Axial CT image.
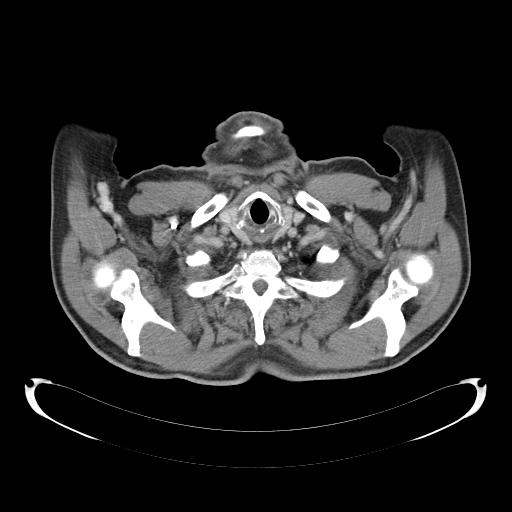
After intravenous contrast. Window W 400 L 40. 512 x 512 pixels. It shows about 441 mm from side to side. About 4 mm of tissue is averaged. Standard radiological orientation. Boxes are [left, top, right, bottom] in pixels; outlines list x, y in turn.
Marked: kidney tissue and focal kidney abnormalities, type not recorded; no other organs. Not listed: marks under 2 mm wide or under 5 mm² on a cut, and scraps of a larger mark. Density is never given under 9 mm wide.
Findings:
No kidney is on this slice, which lies about 27 cm above the level of the kidneys.